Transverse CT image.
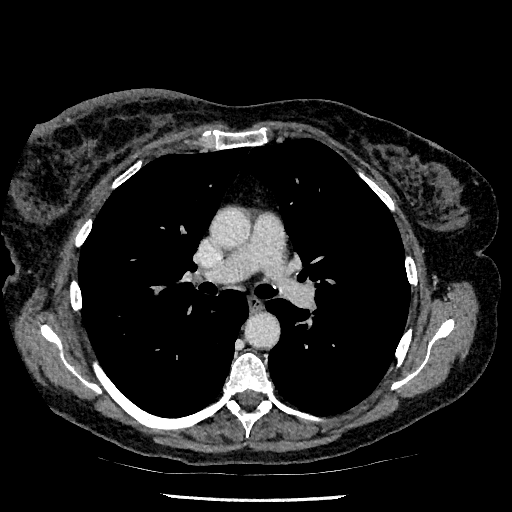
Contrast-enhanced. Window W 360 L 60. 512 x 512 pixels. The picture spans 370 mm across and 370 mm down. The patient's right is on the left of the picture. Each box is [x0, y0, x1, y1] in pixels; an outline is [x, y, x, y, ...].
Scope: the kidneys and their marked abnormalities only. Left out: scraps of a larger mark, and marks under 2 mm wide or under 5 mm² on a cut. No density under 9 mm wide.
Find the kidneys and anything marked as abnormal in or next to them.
No kidney is on this slice, which lies about 16 cm above the level of the kidneys.